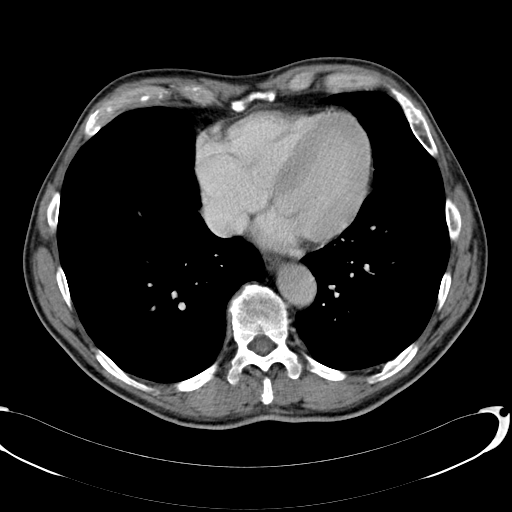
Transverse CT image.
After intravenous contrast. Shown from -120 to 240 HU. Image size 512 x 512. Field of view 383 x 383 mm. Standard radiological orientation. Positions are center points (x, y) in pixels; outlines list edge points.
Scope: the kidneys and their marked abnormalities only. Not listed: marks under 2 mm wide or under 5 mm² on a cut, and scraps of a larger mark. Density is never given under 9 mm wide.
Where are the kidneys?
No kidney is on this slice, which lies about 8 cm above the level of the kidneys.
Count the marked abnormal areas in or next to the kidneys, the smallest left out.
None.